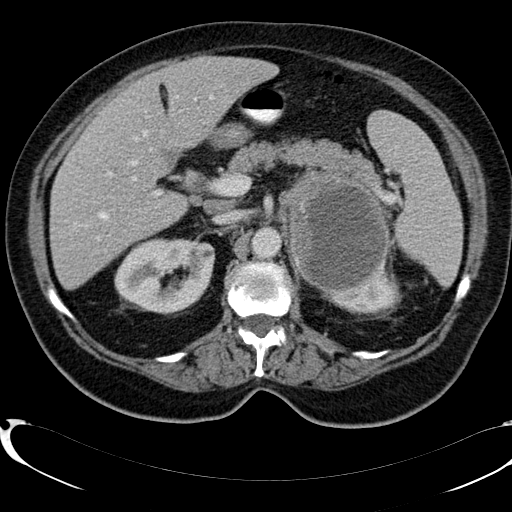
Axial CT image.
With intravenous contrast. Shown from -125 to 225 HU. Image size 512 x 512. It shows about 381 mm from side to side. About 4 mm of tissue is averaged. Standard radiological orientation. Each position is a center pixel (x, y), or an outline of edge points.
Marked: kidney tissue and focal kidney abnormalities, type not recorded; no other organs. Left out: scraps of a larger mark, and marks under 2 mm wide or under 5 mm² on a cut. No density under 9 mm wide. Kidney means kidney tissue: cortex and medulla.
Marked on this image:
Right kidney tissue: outline (156, 239) (164, 239) (165, 241) (174, 241) (175, 239) (183, 239) (184, 241) (207, 243) (212, 247) (212, 250) (209, 249) (204, 252) (204, 254) (207, 257) (209, 258) (214, 256) (214, 269) (212, 272) (211, 280) (208, 283) (206, 290) (204, 291) (199, 300) (196, 301) (194, 304) (188, 306) (187, 308) (178, 310) (175, 313) (157, 313) (153, 312) (152, 310) (146, 310) (141, 308) (139, 305) (136, 305) (133, 302) (129, 302) (124, 297) (122, 297) (116, 288) (116, 274) (124, 259) (136, 247) (143, 245) (146, 242) (155, 241). Left kidney tissue: outline (372, 273) (386, 275) (388, 283) (395, 290) (396, 295) (398, 296) (398, 300) (394, 303) (394, 305) (388, 306) (387, 308) (381, 309) (379, 312) (375, 313) (356, 313) (341, 308) (333, 302) (333, 294) (359, 284) (360, 282) (366, 280).
7 x 4 mm focal abnormality of the right kidney, anteromedial part, at center (193, 251). 7 x 6 mm focal abnormality of the right kidney, medial part, at center (208, 253). Mass next to the left kidney, 90 x 75 mm, outline (316, 173) (333, 173) (345, 177) (368, 191) (377, 203) (385, 227) (385, 246) (380, 265) (367, 280) (340, 291) (328, 291) (314, 285) (299, 270) (294, 260) (292, 252) (292, 242) (290, 235) (290, 225) (292, 217) (292, 208) (290, 204) (291, 191) (294, 185) (300, 179) (307, 175); more likely adrenal than renal; about 30 HU inside, hypodense to the adjacent parenchyma (100 HU).